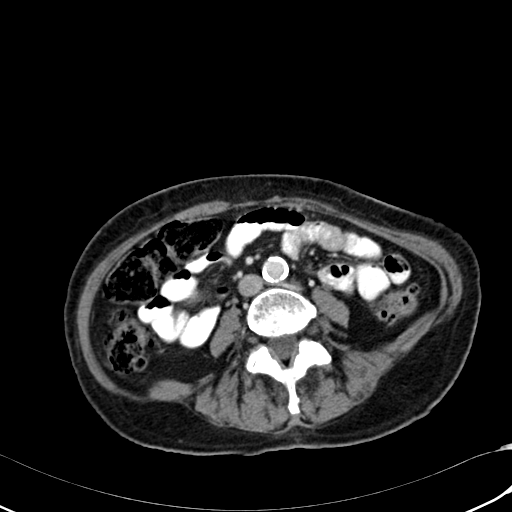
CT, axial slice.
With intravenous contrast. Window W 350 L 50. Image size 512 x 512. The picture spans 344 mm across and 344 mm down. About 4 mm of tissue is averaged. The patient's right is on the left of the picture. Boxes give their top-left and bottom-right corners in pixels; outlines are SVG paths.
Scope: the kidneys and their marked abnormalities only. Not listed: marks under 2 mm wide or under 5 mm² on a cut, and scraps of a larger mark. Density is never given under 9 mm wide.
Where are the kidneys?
No kidney is on this slice, which lies less than 3 cm below the level of the kidneys.
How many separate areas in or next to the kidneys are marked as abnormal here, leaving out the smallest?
None.